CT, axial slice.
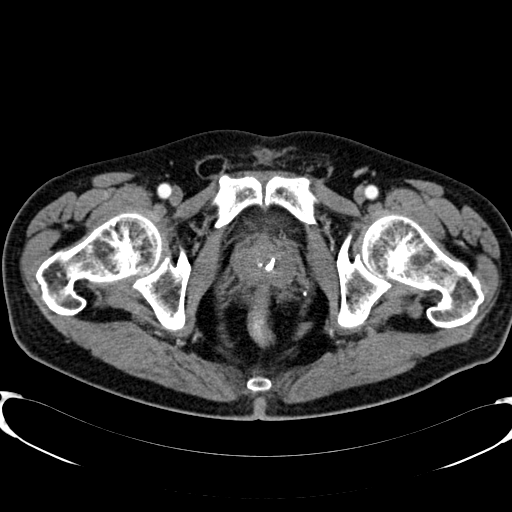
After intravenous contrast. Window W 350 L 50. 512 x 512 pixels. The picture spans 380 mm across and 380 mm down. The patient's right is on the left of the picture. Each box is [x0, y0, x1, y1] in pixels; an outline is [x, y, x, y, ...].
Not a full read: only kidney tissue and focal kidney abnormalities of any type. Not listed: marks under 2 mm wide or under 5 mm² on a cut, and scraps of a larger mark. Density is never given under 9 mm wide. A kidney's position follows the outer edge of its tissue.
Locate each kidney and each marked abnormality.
This slice is about 21 cm below the level of the kidneys and shows no kidney.